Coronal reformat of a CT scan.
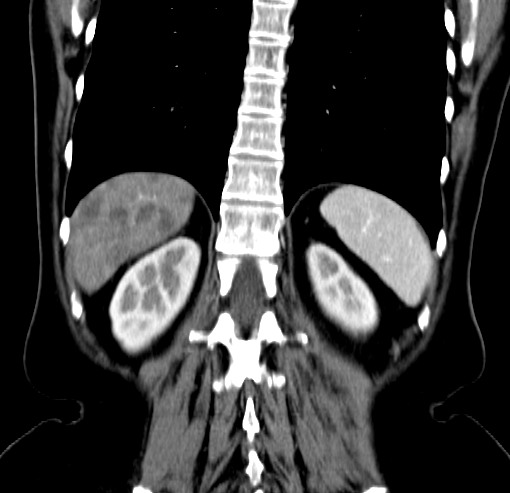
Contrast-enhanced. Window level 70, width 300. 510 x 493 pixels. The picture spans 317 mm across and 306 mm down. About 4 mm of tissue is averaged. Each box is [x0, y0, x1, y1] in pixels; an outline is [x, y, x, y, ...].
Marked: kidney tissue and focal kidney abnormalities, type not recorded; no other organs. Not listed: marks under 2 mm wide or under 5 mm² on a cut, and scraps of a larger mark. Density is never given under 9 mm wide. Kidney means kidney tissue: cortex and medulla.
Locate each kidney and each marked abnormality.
The right renal parenchyma is at [107, 235, 202, 352]. Left kidney tissue: [306, 241, 380, 333].
The right kidney shows no marked abnormality here.